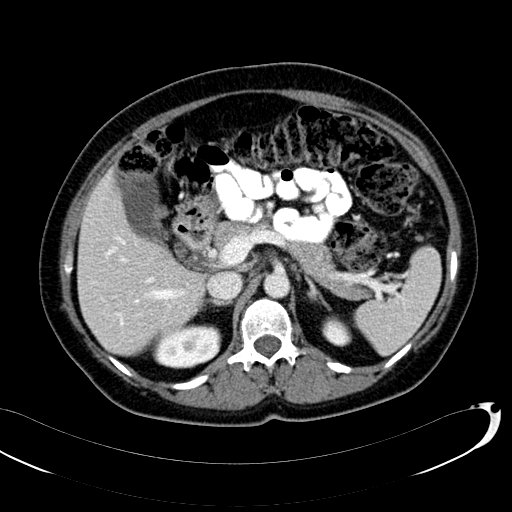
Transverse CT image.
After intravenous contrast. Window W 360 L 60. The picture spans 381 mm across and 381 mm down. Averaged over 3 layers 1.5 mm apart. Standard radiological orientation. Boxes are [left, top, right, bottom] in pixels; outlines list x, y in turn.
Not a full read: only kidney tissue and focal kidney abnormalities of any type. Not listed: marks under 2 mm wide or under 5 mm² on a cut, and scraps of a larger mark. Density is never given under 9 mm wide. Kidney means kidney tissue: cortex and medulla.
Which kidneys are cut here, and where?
Right kidney tissue: [153, 325, 222, 370]; the slice crosses its upper pole. Left kidney tissue: [321, 315, 353, 347], at the level of its upper pole.
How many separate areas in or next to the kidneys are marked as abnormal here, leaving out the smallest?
None.
No lesion is recorded in either kidney on this cut.